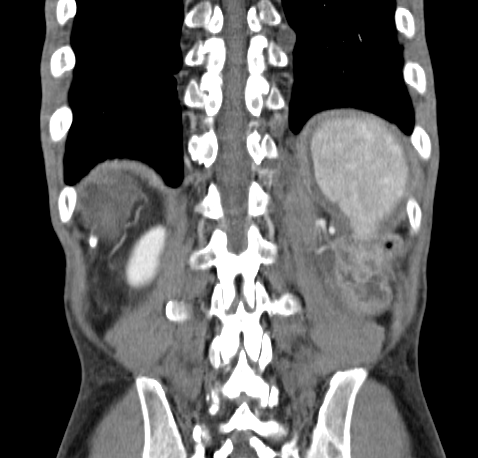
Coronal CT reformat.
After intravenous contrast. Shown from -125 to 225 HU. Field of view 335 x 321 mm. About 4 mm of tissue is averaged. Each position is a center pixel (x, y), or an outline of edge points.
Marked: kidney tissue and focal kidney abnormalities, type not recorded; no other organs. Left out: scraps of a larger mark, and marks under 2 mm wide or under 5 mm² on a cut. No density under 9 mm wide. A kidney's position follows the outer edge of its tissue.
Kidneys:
Right kidney tissue: outline (159, 228) (163, 231) (164, 237) (158, 256) (157, 266) (153, 275) (142, 285) (130, 284) (128, 274) (129, 265) (130, 259) (136, 246) (145, 235) (148, 234) (150, 231). No left kidney on this image.
No focal abnormality is recorded in the right kidney on this cut.